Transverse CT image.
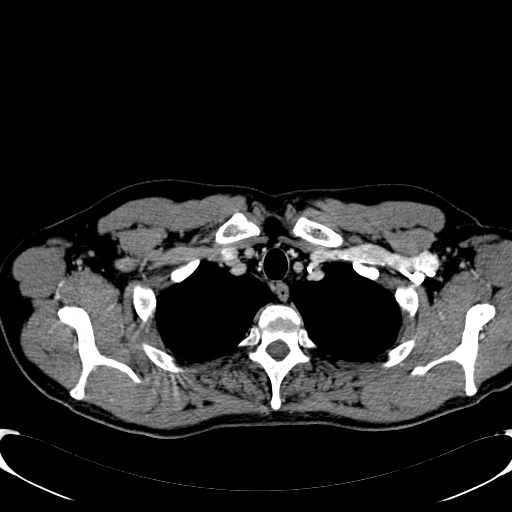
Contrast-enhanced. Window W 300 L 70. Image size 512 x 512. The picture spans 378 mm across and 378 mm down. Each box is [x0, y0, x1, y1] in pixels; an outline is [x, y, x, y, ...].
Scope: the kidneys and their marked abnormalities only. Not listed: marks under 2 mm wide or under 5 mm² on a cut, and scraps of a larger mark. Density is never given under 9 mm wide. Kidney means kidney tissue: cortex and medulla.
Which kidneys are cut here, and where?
No kidney is on this slice, which lies roughly 27 cm above the level of the kidney.
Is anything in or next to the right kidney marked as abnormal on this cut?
No.
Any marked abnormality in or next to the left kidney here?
No.